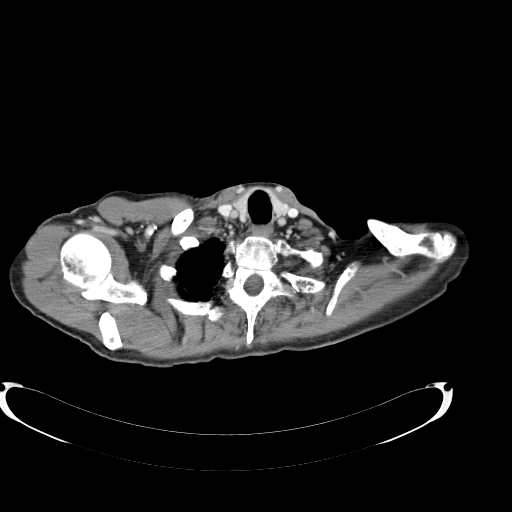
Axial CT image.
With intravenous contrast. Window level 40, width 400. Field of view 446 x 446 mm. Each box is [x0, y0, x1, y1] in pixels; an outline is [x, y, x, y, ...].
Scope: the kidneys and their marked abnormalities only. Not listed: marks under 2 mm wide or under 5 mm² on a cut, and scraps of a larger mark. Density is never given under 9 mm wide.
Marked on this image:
This slice is roughly 29 cm above the level of the kidneys and shows no kidney.